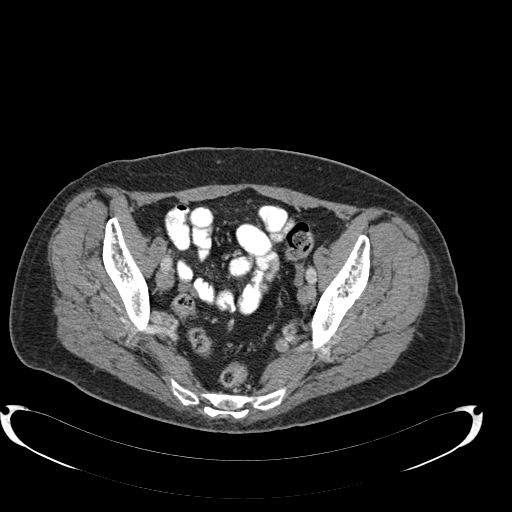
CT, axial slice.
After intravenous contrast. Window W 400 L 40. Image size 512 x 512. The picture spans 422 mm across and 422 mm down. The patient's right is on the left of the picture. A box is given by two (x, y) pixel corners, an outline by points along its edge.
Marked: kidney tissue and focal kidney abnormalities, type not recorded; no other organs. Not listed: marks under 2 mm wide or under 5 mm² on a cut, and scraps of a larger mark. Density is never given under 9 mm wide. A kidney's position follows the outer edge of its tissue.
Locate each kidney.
The slice lies below the level of the kidneys, by roughly 12 cm; no kidney tissue is cut.
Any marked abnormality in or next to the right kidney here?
No.
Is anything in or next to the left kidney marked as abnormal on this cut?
No.